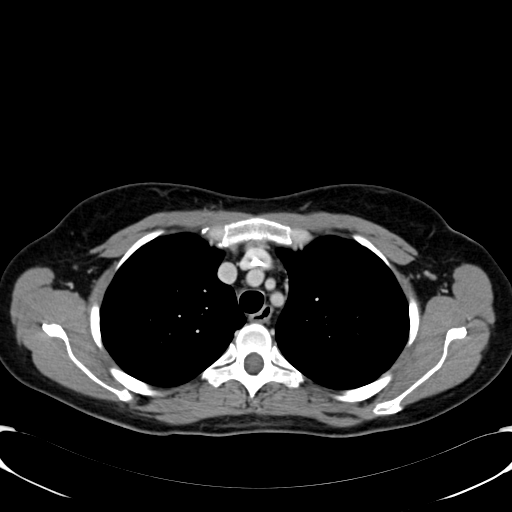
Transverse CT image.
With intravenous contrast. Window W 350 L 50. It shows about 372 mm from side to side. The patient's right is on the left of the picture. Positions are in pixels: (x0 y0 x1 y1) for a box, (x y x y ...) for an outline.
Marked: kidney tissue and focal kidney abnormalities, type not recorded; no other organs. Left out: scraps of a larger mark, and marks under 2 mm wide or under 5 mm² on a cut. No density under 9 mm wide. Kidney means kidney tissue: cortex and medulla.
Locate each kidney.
This slice is roughly 17 cm above the level of the kidneys and shows no kidney.
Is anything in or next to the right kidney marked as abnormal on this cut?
No.
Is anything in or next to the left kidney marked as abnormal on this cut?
No.